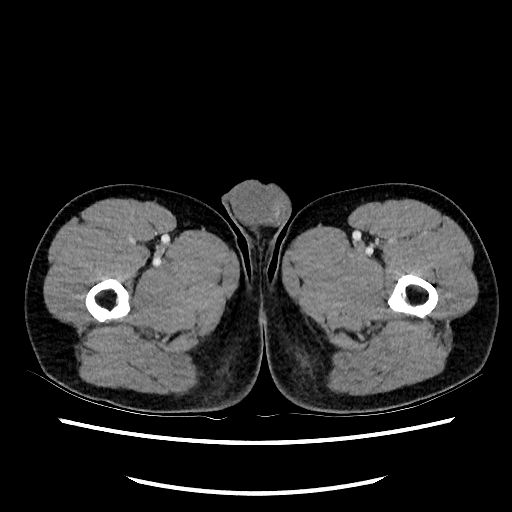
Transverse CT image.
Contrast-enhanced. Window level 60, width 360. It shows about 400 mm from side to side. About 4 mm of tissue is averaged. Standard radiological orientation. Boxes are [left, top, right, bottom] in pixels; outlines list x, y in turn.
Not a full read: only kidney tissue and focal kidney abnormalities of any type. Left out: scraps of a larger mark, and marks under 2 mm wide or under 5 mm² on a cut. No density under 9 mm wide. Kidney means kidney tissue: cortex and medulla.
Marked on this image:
The slice lies below the level of the kidneys, by roughly 27 cm; no kidney tissue is cut.